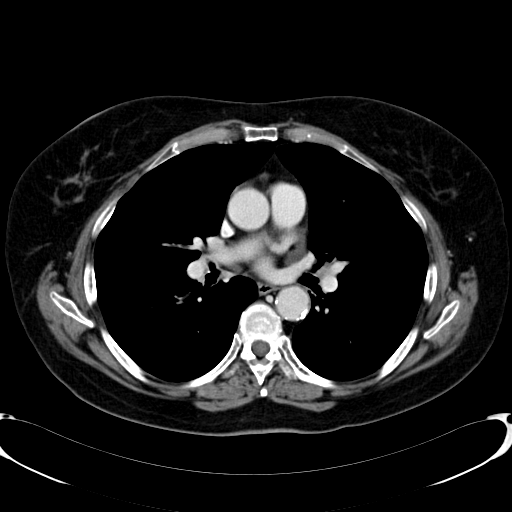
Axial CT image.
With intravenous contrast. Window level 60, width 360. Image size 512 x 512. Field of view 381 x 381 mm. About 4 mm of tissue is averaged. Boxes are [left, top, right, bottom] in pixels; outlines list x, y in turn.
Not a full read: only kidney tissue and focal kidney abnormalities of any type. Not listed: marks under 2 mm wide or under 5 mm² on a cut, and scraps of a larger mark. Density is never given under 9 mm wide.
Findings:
This slice is about 13 cm above the level of the kidney and shows no kidney.